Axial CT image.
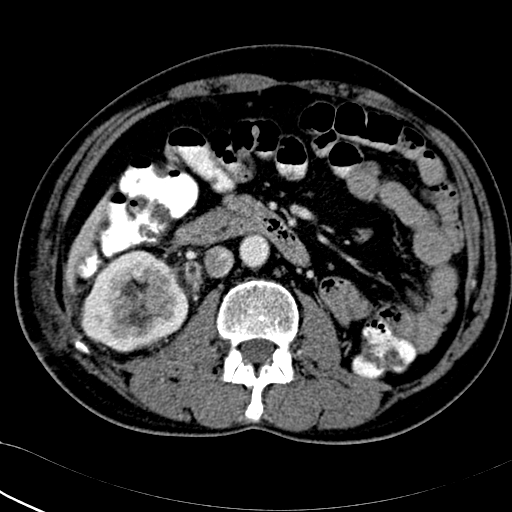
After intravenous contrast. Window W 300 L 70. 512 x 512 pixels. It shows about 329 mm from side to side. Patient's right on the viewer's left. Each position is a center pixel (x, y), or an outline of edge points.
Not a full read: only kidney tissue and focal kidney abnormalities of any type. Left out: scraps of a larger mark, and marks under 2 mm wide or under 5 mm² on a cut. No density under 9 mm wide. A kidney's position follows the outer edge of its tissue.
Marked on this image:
Right kidney tissue: outline (133, 250) (144, 250) (152, 254) (156, 259) (161, 260) (166, 267) (170, 270) (173, 270) (177, 286) (187, 296) (188, 313) (187, 319) (185, 316) (179, 326) (171, 334) (167, 336) (161, 336) (161, 338) (158, 340) (153, 340) (149, 344) (137, 350) (118, 351) (114, 350) (113, 347) (109, 345) (106, 341) (95, 341) (85, 333) (84, 323) (82, 321) (82, 311) (84, 307) (84, 302) (92, 295) (94, 290) (94, 284) (103, 270) (114, 263) (124, 253) (132, 252), cut through its lower pole. The left kidney is not seen on this cut.
- The right kidney has an abnormality of 4.4 x 2.7 cm, posteromedial part, outline (151, 284) (162, 284) (160, 285) (165, 286) (171, 294) (169, 295) (170, 295) (176, 297) (176, 300) (178, 302) (174, 317) (168, 321) (161, 318) (152, 321) (151, 314) (146, 310) (144, 306) (138, 309) (131, 309) (128, 315) (134, 325) (142, 327) (146, 324) (150, 324) (145, 329) (144, 334) (142, 336) (130, 337) (121, 335) (114, 327) (114, 324) (117, 322) (117, 317) (114, 312) (115, 306) (118, 303) (147, 302) (148, 302) (145, 300) (147, 297) (146, 287); about 80 HU inside, hypodense to the adjacent parenchyma (125 HU).